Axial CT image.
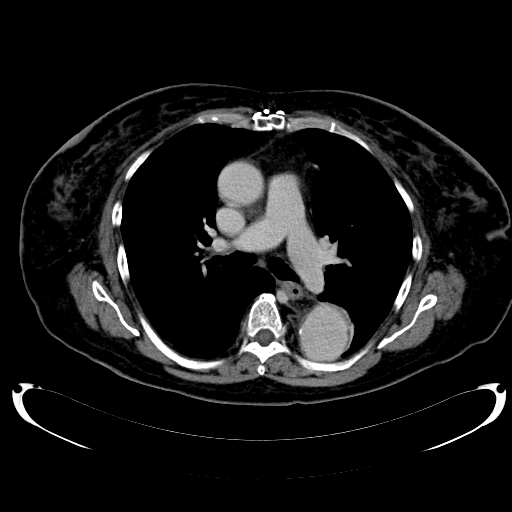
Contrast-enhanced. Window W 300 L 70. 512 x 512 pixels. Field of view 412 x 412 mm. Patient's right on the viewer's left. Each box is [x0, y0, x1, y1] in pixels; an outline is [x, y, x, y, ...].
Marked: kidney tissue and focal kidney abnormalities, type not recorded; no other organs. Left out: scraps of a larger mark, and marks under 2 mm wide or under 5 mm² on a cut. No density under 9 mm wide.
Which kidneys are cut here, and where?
The slice lies above the level of the kidneys, by about 15 cm; no kidney tissue is cut.
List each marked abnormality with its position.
None.